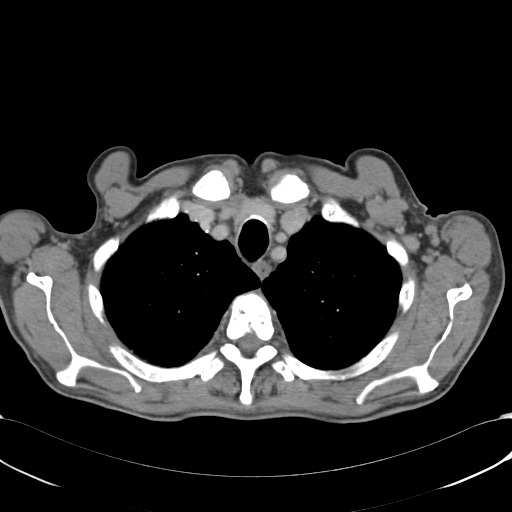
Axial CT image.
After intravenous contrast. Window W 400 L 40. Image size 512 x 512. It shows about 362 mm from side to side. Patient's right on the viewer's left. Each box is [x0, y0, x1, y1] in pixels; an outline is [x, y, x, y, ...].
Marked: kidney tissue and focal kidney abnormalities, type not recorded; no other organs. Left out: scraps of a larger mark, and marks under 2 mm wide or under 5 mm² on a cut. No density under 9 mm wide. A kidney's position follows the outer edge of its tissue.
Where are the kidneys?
No kidney is on this slice, which lies about 25 cm above the level of the kidneys.
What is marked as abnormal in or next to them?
None.